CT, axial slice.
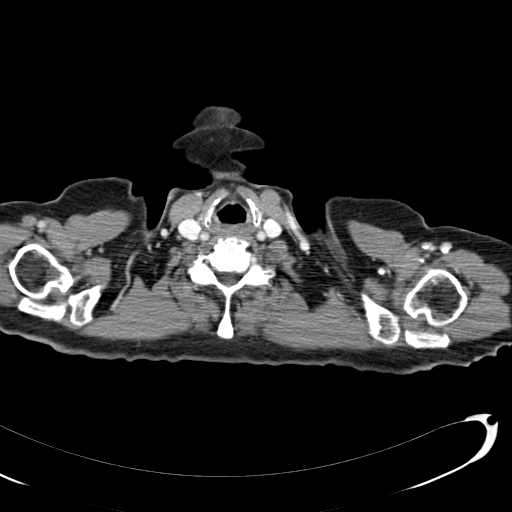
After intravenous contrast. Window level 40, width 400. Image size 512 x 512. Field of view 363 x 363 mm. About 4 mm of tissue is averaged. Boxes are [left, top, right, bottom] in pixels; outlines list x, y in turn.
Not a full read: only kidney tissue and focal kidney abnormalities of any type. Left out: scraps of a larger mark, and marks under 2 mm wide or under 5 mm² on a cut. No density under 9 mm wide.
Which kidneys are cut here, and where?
The slice lies above the level of the kidneys, by roughly 28 cm; no kidney tissue is cut.
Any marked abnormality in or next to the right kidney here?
No.
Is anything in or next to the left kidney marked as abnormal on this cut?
No.